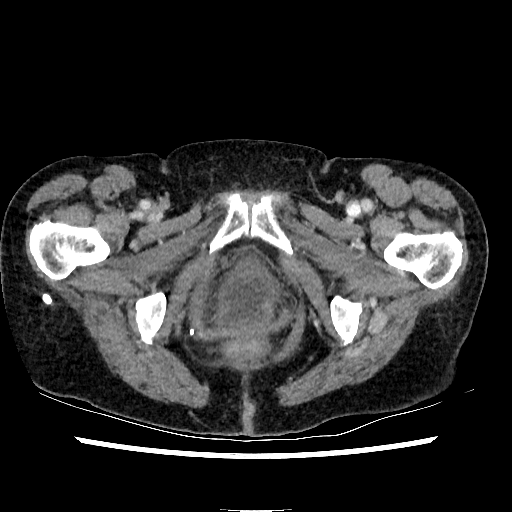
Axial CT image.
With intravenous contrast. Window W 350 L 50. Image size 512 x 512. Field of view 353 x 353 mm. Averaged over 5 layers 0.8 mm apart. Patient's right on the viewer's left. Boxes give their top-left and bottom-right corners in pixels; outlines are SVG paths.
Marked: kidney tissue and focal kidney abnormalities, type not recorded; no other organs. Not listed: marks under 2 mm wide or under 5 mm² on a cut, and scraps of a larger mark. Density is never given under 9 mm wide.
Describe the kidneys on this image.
This slice is about 18 cm below the level of the kidneys and shows no kidney.